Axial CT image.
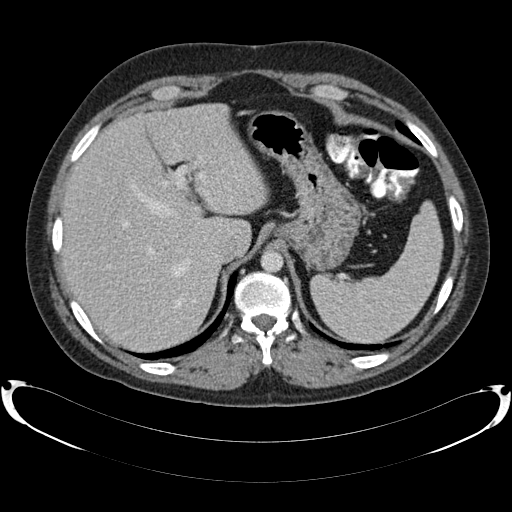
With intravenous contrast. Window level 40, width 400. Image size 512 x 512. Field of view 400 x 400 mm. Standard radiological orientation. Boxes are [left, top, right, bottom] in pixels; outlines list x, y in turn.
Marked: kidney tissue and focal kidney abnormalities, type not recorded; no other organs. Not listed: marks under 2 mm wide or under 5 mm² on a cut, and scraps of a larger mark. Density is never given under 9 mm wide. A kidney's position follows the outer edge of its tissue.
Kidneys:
The slice lies above the level of the kidneys, by about 4 cm; no kidney tissue is cut.